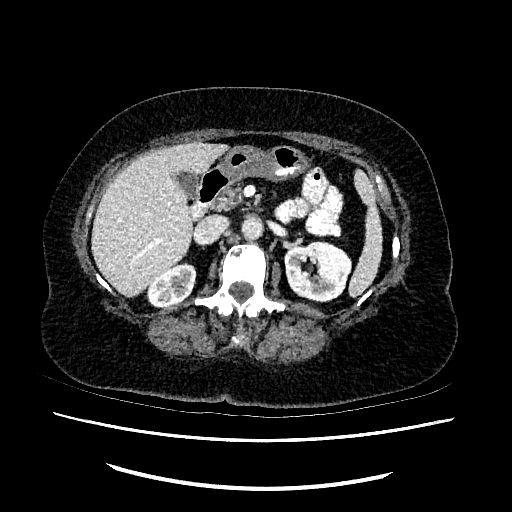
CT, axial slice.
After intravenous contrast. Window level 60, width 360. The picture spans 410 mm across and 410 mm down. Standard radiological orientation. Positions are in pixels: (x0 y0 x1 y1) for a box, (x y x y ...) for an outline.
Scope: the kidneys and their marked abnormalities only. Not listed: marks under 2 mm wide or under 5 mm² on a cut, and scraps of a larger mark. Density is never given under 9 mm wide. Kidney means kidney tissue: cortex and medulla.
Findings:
Right kidney tissue: (146 262 198 309); the slice crosses its upper pole. Left kidney (282 240 353 304).
The left kidney shows no marked focal lesion here.